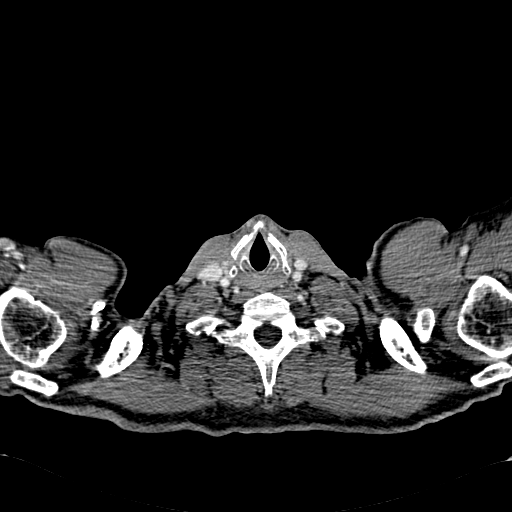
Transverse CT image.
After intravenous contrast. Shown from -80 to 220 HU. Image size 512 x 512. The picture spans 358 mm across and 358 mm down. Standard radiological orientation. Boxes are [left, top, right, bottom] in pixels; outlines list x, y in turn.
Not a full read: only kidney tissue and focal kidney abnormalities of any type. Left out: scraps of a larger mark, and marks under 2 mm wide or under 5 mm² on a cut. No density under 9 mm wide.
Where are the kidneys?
This slice is about 29 cm above the level of the kidney and shows no kidney.
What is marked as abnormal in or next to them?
None.